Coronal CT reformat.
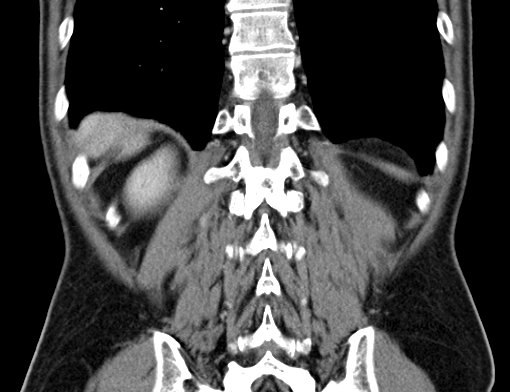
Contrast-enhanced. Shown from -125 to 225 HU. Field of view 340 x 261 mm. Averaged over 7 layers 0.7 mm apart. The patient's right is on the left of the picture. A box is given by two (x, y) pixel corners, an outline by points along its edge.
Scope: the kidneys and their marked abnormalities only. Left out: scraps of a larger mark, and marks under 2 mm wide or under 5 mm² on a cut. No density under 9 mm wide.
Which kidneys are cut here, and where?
Right kidney tissue: outline (161, 150) (169, 150) (175, 155) (175, 178) (172, 183) (172, 186) (166, 197) (158, 205) (145, 212) (136, 212) (126, 202) (125, 199) (125, 188) (127, 182) (131, 174) (141, 163). The left kidney is not seen on this cut.
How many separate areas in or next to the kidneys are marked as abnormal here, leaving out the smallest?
None.
No lesion is recorded in the right kidney on this cut.